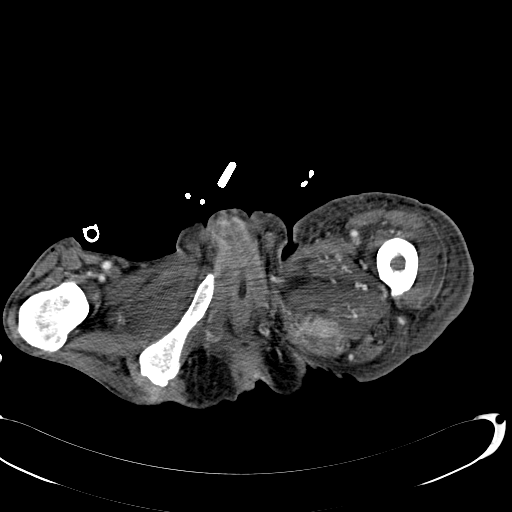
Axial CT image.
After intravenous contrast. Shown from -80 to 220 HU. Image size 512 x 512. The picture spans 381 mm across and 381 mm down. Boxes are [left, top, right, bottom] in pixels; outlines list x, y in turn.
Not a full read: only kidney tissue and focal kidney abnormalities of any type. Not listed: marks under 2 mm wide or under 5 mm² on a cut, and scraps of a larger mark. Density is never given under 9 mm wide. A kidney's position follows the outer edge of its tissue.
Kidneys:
The slice lies below the level of the kidney, by about 18 cm; no kidney tissue is cut.